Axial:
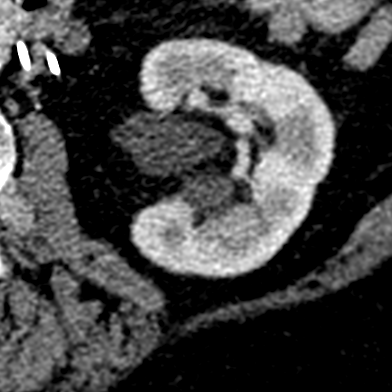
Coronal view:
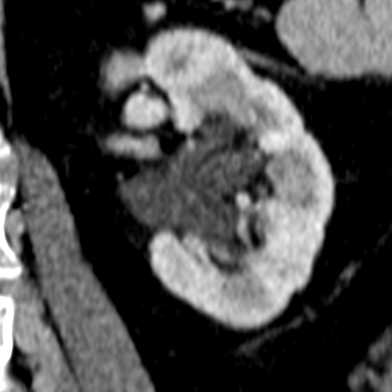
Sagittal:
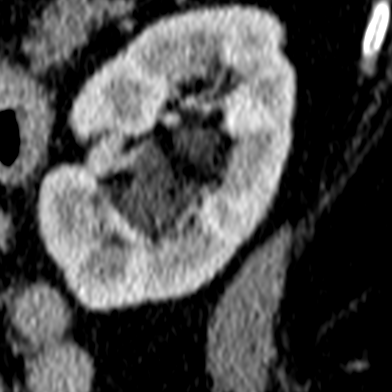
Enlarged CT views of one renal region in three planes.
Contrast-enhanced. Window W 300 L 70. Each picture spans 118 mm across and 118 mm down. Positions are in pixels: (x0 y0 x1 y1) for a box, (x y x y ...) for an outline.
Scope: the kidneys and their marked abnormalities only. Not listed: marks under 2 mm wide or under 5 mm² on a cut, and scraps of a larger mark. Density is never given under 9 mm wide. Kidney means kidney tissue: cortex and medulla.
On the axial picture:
Left kidney tissue: outline (174 39 212 39 216 42 229 42 237 45 240 50 245 50 259 58 275 61 278 66 287 67 299 73 306 80 307 84 318 92 327 110 332 112 332 120 335 124 335 157 332 160 332 165 327 168 323 180 318 185 315 199 310 202 310 209 304 221 298 230 291 234 290 238 282 246 282 249 277 251 276 255 263 264 259 264 251 269 243 269 239 275 225 275 221 278 211 275 186 275 182 269 172 269 154 263 138 249 135 243 135 233 133 230 135 217 147 208 158 205 161 200 166 200 169 197 181 197 191 212 201 222 205 222 208 217 227 214 233 208 244 205 251 193 254 168 257 162 262 159 266 148 271 145 274 138 274 131 264 111 244 103 234 103 228 95 214 89 203 89 198 92 192 92 184 100 180 101 178 108 171 108 167 111 155 111 149 108 143 96 143 62 155 45 170 42); the slice crosses its mid portion.
- Marked area at the sinus of the left kidney, outline (155 117 179 117 212 142 213 152 207 162 224 183 224 192 221 196 221 210 217 214 203 217 193 213 188 205 187 182 183 178 182 180 163 180 154 170 151 154 137 153 127 144 127 136 133 128 138 125 144 125); as with every area marked in the sinus, lesion and collecting system are not told apart; attenuation near 10 HU, darker than the nearby kidney tissue (about 105 HU).
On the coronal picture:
Left kidney tissue: outline (184 28 203 29 209 33 222 36 237 46 257 74 267 76 273 84 280 88 301 115 302 123 306 130 315 136 325 159 332 167 334 176 334 207 332 216 327 221 321 251 314 269 310 273 301 292 291 297 284 311 278 314 271 322 251 332 241 332 228 325 217 323 206 314 184 303 170 293 153 270 150 260 150 244 153 235 164 228 191 243 198 244 211 259 227 272 233 272 247 264 265 241 268 200 273 188 268 177 267 157 257 152 246 133 225 119 213 117 205 120 193 129 178 128 168 96 160 85 150 79 146 78 135 84 124 85 119 89 112 89 105 83 105 66 114 56 141 55 156 36 169 30).
- Marked area at the sinus of the left kidney, outline (183 149 209 149 216 154 239 154 245 156 239 161 247 166 247 172 234 176 247 179 255 187 250 189 230 189 226 193 218 194 214 197 222 203 228 204 235 209 247 211 236 220 224 222 225 231 229 237 218 245 196 243 195 240 201 237 188 229 175 229 158 219 146 219 133 212 129 192 126 189 114 186 135 183 142 175 164 166 159 164 153 164 151 160 171 159 179 150).
- Area marked in the left renal sinus, outline (210 124 228 124 230 125 231 126 232 136 236 143 234 144 191 144 189 141 197 136 207 125).
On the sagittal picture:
Left kidney tissue: outline (211 5 255 7 274 17 280 26 283 37 283 52 294 73 295 96 291 143 288 155 283 163 277 188 266 208 261 223 248 236 222 270 196 292 185 295 175 302 144 303 105 312 94 311 79 302 52 257 45 250 39 228 39 195 45 176 50 174 60 164 85 163 94 176 100 206 108 213 114 225 115 236 118 239 120 239 125 232 129 232 135 242 140 239 157 241 165 235 176 232 182 225 193 221 201 200 222 182 230 156 233 142 226 126 224 99 230 85 230 78 228 76 216 68 209 73 202 73 184 82 175 95 165 104 153 125 139 134 129 135 124 140 111 135 99 135 89 141 82 140 75 133 72 115 77 96 91 76 114 55 119 54 147 26 154 24 165 15 176 15 184 10).
- Area marked in the left renal sinus, outline (175 129 218 130 220 133 215 142 218 150 215 154 184 158 181 151 175 149 172 157 164 163 163 166 166 173 176 174 187 181 179 188 179 192 185 202 173 207 178 210 179 223 167 229 128 228 127 225 134 221 128 217 129 211 122 202 121 191 125 184 135 181 128 178 135 172 135 166 126 161 132 159 142 149 173 149 173 139 175 137 171 131).
The marked area at (125 115 226 219) (axial), (112 147 257 247) (coronal) and (119 127 222 231) (sagittal) is one and the same: left renal sinus.